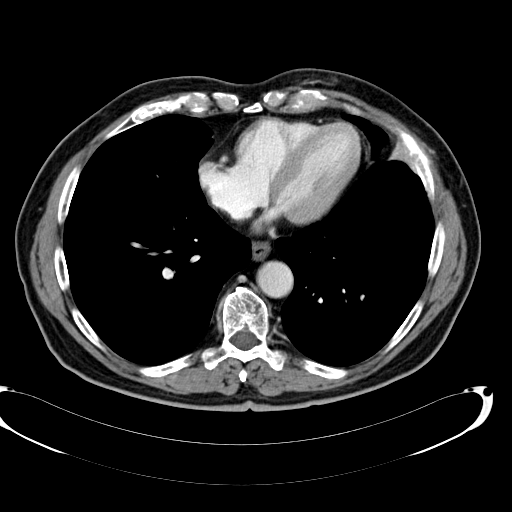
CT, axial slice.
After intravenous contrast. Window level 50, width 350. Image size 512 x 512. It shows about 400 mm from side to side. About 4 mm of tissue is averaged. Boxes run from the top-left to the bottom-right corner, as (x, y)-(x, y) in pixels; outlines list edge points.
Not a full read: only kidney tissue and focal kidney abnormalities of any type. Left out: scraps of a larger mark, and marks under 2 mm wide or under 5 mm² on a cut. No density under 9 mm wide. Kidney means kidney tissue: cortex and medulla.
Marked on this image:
This slice is about 10 cm above the level of the kidney and shows no kidney.